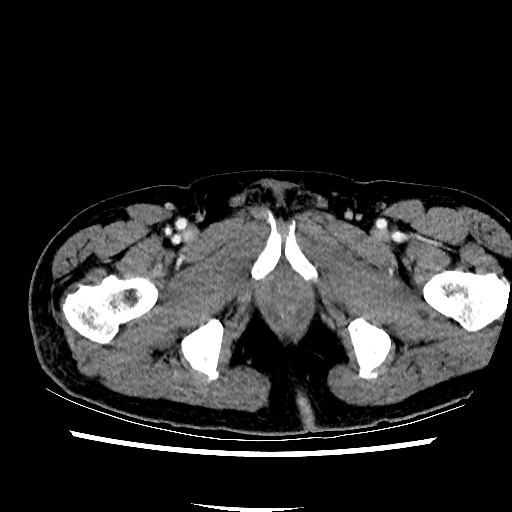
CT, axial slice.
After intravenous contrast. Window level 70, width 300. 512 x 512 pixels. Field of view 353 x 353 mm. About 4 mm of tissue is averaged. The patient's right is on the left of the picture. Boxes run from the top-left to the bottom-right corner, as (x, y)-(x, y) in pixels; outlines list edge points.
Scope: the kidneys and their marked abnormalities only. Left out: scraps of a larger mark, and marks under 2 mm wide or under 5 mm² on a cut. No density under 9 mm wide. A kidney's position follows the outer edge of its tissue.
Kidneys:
No kidney is on this slice, which lies about 22 cm below the level of the kidneys.